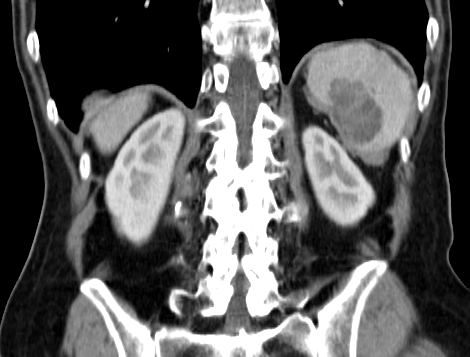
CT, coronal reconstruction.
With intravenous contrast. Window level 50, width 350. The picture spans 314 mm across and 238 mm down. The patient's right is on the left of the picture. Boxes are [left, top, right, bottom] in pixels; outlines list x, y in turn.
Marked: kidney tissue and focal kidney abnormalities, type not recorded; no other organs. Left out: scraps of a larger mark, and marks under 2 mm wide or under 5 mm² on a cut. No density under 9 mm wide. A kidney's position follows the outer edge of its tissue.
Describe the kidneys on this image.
The right renal parenchyma is at [104, 106, 187, 243]. Left kidney [301, 124, 376, 227].
The left kidney shows no marked focal abnormality here.